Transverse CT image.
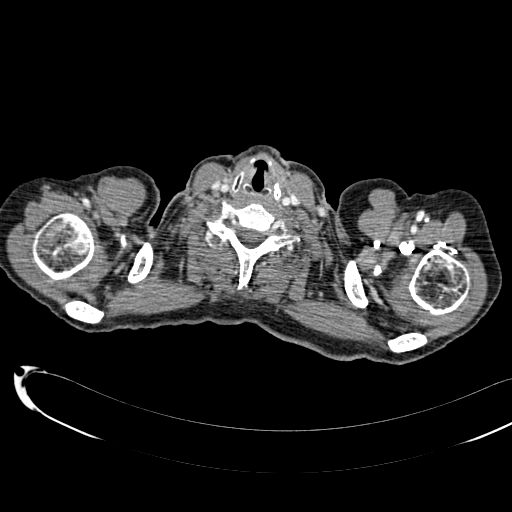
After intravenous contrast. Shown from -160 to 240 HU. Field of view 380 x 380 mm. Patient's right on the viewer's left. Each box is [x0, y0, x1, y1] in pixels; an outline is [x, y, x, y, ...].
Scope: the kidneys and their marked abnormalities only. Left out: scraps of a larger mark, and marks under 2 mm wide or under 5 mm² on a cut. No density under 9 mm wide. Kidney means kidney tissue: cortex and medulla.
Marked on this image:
No kidney is on this slice, which lies roughly 26 cm above the level of the kidneys.